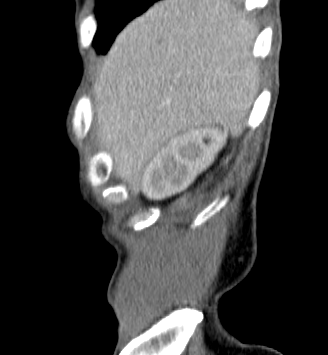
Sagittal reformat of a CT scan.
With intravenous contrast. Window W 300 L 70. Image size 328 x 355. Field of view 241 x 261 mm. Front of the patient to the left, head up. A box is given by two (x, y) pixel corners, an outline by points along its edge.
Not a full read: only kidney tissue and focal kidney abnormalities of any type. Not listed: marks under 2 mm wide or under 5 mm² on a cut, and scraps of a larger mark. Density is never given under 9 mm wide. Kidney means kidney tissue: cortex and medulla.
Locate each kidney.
Right kidney (137, 126)-(226, 202).
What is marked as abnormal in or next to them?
Focal abnormality of the right kidney, 6 mm, at (201, 136)-(212, 145).